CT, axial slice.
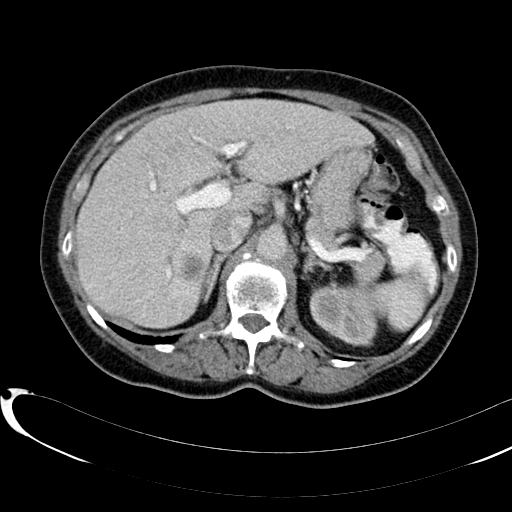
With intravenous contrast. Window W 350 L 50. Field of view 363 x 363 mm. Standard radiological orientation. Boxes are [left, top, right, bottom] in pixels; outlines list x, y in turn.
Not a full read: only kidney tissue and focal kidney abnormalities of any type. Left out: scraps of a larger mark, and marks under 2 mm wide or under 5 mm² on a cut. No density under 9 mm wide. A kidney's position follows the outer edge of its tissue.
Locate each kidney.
The right kidney is not seen on this cut. Left kidney tissue: [308, 282, 379, 348], at the level of its upper pole.
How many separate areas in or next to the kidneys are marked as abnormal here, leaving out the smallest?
None.
No abnormality is recorded in the left kidney on this cut.